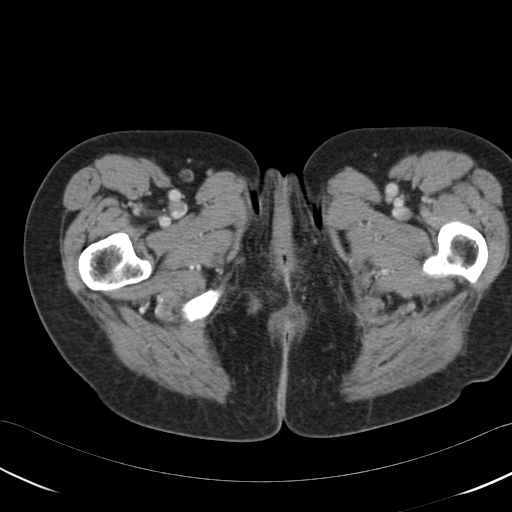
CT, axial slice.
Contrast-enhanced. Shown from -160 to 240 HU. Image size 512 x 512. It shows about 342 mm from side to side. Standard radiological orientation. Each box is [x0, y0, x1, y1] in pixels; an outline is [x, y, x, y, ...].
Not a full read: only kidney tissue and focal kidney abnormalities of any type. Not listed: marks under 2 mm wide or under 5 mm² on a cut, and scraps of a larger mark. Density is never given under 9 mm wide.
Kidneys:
The slice lies below the level of the kidneys, by about 20 cm; no kidney tissue is cut.